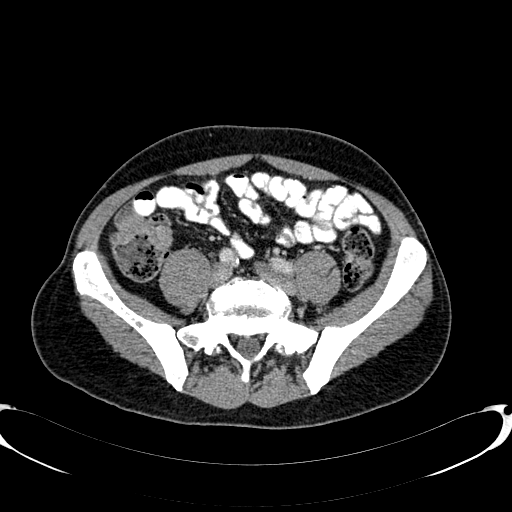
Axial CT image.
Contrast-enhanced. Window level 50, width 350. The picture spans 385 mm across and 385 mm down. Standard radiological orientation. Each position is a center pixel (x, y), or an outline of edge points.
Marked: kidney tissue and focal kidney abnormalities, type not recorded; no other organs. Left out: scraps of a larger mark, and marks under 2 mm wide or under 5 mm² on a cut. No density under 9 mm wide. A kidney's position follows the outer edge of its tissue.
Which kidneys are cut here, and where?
This slice is roughly 5 cm below the level of the kidneys and shows no kidney.
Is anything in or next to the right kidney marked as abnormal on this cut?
No.
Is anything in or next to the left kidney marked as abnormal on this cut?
No.